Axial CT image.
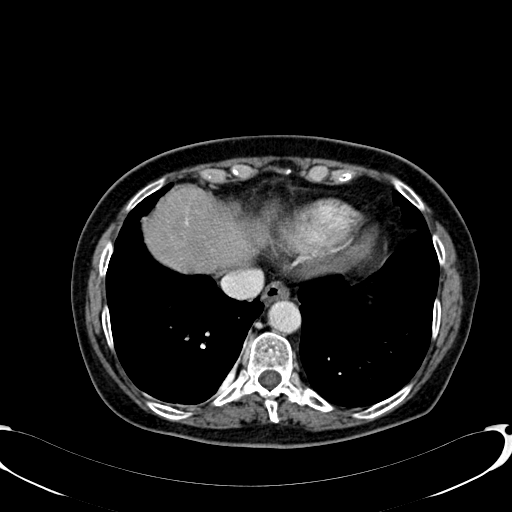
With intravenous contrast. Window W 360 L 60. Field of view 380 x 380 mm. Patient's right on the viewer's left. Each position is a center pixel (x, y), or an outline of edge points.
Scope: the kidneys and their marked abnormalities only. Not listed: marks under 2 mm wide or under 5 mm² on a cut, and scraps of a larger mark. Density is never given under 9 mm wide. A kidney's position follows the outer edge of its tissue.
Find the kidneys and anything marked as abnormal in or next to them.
The slice lies above the level of the kidneys, by roughly 6 cm; no kidney tissue is cut.